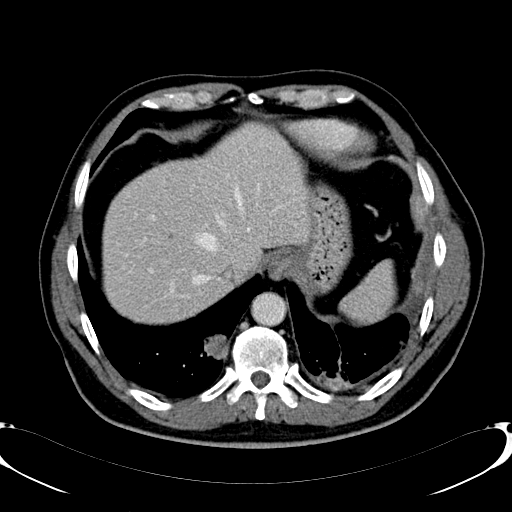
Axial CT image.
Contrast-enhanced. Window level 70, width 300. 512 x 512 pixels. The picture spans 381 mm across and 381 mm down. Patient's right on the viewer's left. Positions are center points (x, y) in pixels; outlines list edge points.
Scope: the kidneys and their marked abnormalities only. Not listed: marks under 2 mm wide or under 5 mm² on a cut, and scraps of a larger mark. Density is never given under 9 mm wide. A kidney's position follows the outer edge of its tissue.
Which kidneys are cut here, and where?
No kidney is on this slice, which lies roughly 6 cm above the level of the kidneys.
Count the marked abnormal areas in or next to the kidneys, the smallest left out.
None.